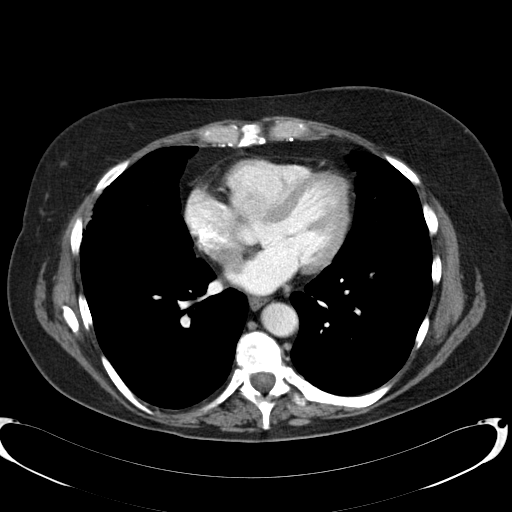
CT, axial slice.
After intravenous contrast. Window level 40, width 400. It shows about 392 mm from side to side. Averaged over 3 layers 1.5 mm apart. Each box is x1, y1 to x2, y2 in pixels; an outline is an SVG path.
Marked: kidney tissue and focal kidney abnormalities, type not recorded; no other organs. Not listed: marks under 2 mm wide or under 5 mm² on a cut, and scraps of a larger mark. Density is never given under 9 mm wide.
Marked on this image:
This slice is about 12 cm above the level of the kidneys and shows no kidney.